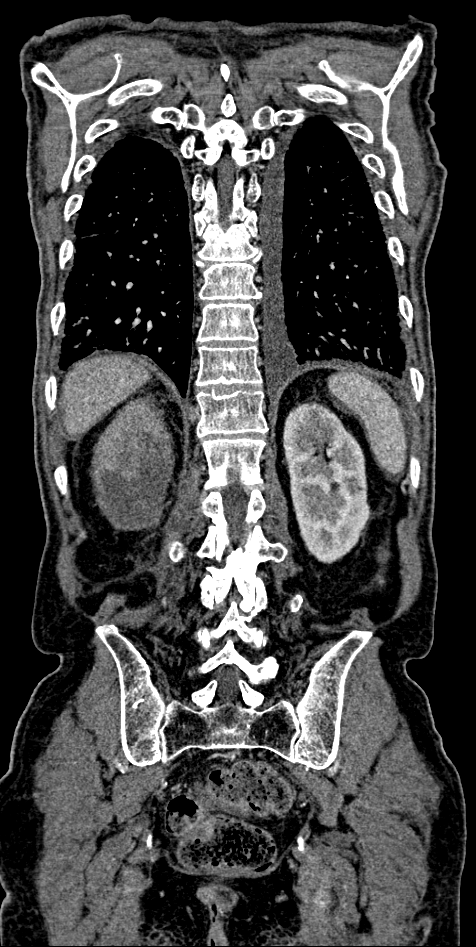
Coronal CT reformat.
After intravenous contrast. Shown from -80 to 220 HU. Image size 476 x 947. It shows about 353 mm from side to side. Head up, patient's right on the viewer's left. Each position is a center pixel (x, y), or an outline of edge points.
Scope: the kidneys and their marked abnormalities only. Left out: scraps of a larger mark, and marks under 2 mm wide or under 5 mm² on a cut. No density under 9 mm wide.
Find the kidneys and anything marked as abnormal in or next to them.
Right kidney tissue: outline (131, 404) (148, 408) (159, 414) (165, 420) (173, 434) (169, 442) (174, 453) (167, 454) (162, 452) (151, 452) (143, 454) (125, 454) (116, 459) (109, 466) (104, 476) (104, 483) (102, 486) (104, 494) (108, 501) (107, 506) (98, 501) (99, 493) (93, 481) (92, 474) (95, 466) (96, 458) (92, 455) (92, 452) (98, 446) (99, 441) (116, 418). Left kidney tissue: outline (306, 403) (317, 403) (329, 408) (345, 427) (349, 435) (355, 439) (359, 448) (362, 450) (362, 455) (365, 460) (367, 502) (369, 504) (370, 509) (369, 519) (361, 533) (357, 544) (347, 554) (331, 563) (322, 562) (319, 560) (308, 550) (304, 542) (297, 522) (296, 511) (293, 505) (291, 493) (291, 479) (289, 477) (289, 471) (286, 466) (283, 440) (283, 424) (288, 412) (292, 408).
- Focal lesion of the right kidney, 70 x 55 mm, outline (149, 452) (164, 452) (173, 455) (173, 464) (162, 476) (167, 477) (168, 482) (165, 487) (167, 494) (162, 501) (163, 511) (158, 519) (159, 523) (156, 525) (142, 528) (112, 527) (112, 523) (108, 521) (108, 502) (102, 489) (104, 482) (104, 475) (109, 465) (119, 456) (123, 454) (141, 454); attenuation near 30 HU, darker than the nearby kidney tissue (about 55 HU).
- Focal lesion of the left kidney, at center (315, 419); seen only at its margin on this cut.
- Left renal focal lesion, interpolar region, at center (335, 489).